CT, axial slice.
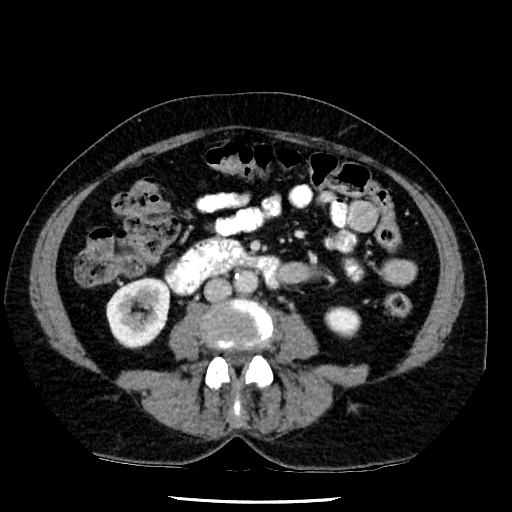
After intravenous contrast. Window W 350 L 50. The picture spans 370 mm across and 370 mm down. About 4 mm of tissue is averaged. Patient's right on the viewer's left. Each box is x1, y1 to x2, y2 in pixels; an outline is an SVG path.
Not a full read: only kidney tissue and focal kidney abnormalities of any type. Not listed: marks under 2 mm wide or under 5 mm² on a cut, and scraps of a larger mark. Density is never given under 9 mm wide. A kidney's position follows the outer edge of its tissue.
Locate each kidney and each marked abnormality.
The right renal parenchyma is at x1=105 y1=276 x2=171 y2=349, at the level of its lower pole. Left kidney tissue: x1=324 y1=306 x2=361 y2=336; the slice crosses its lower pole.
No lesion is recorded in either kidney on this cut.